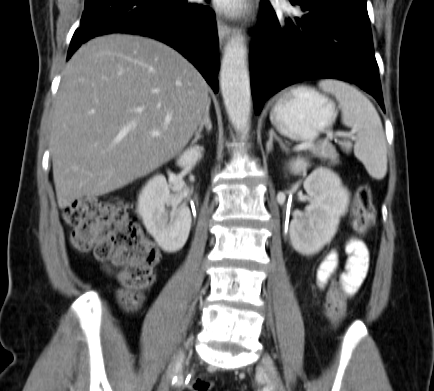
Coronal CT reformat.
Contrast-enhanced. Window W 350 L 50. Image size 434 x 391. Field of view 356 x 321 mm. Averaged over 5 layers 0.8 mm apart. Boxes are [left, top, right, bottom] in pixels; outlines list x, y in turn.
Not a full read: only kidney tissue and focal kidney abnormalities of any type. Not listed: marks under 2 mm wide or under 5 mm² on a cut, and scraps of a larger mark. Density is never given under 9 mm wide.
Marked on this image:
Right kidney tissue: in two parts, outline [160, 174, 164, 176, 170, 191, 188, 208, 191, 215, 191, 227, 188, 239, 184, 245, 178, 251, 175, 252, 164, 251, 158, 245, 156, 240, 146, 228, 138, 212, 138, 201, 143, 188, 151, 178] and outline [192, 148, 197, 148, 201, 152, 200, 158, 195, 164, 186, 166, 182, 166, 178, 164, 180, 157, 186, 151]. Left kidney tissue: in two parts, outline [317, 168, 328, 169, 337, 174, 340, 178, 342, 185, 347, 189, 350, 194, 350, 202, 346, 213, 340, 219, 340, 223, 333, 239, 316, 254, 303, 255, 296, 250, 293, 242, 290, 239, 289, 228, 290, 223, 294, 219, 296, 213, 302, 212, 308, 203, 307, 194, 304, 188, 304, 181, 305, 178] and outline [297, 159, 301, 159, 303, 161, 305, 161, 307, 163, 307, 168, 299, 174, 293, 174, 290, 171, 290, 165, 292, 161, 295, 161].
No lesion is recorded in either kidney on this cut.